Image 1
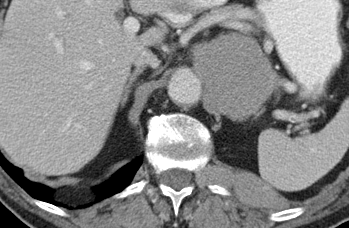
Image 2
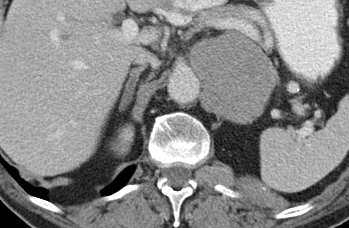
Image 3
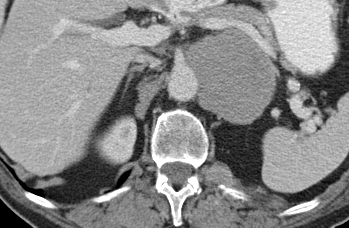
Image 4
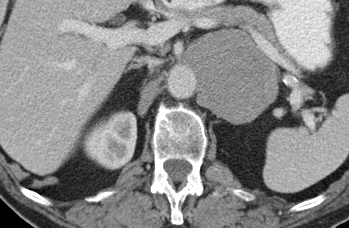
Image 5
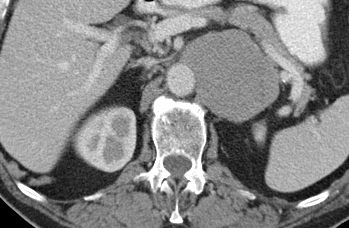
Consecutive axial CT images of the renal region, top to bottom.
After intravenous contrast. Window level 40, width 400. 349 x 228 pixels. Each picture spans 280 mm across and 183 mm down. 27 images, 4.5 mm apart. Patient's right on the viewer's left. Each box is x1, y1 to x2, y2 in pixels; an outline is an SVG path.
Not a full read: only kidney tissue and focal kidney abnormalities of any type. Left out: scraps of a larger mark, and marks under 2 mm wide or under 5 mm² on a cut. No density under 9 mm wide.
Right kidney: first seen on image 2. Left kidney: first seen on image 5. On image 5, right kidney x1=74 y1=105 x2=138 y2=174 and left kidney x1=251 y1=121 x2=268 y2=144.
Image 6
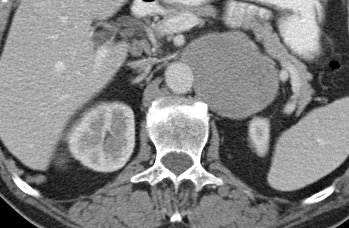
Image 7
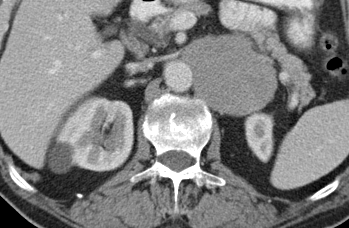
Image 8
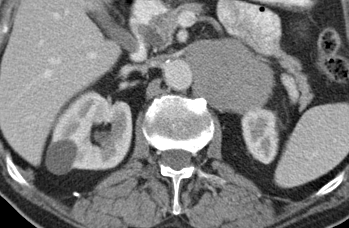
On image 8, right kidney outline M86 94H95L102 99H105L108 103L128 104L127 105L130 108L132 122L130 144L123 160L113 167L104 169L74 168L69 171L77 155V147L72 141L67 139L51 144L50 143L54 130L65 112L76 101Z and left kidney x1=240 y1=107 x2=280 y2=166. The right kidney shows a focal abnormality that goes on past image 8.
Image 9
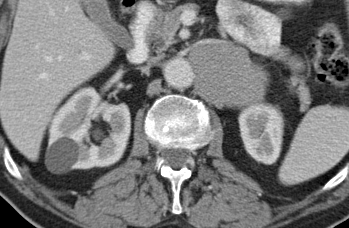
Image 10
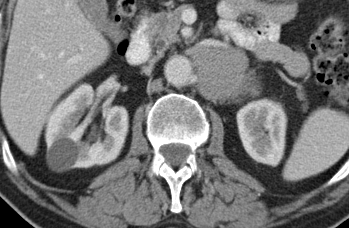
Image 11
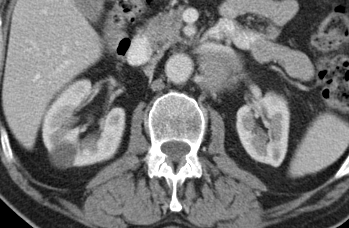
Image 9: right kidney outline M83 88H90L94 90L98 93L99 100L94 120H91L90 117V118V139L86 141L88 144H99L100 140L107 134L109 128L103 121L101 116L103 109L108 104H125L129 111L130 132L123 155L115 163L104 167L70 170L72 165L78 160L80 147L73 140L67 137L61 138L50 147L47 146V143L50 135V127L55 115L73 95Z and left kidney x1=237 y1=102 x2=285 y2=167. A focal abnormality on the right continues beyond image 11.
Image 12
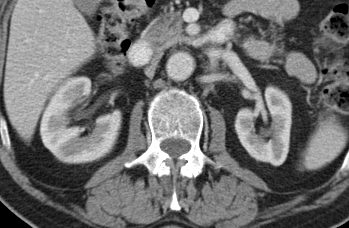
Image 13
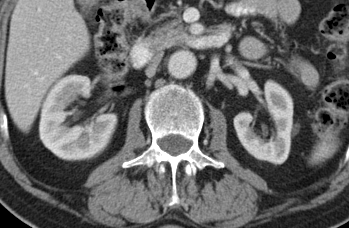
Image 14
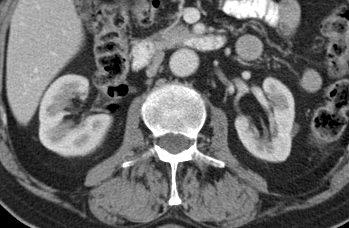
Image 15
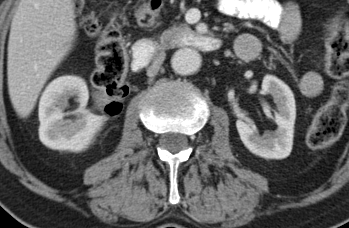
On image 12, right kidney x1=38 y1=74 x2=124 y2=165 and left kidney x1=233 y1=84 x2=293 y2=168. Focal abnormality of the right kidney, 31 by 26 mm, on images 6 to 12, widest on image 9 at x1=45 y1=136 x2=81 y2=174; mean about 10 HU, near water density, hypodense to the adjacent parenchyma (100 HU).
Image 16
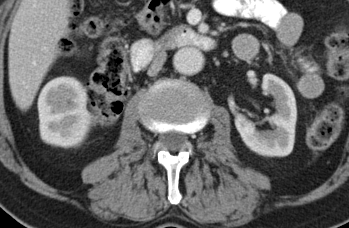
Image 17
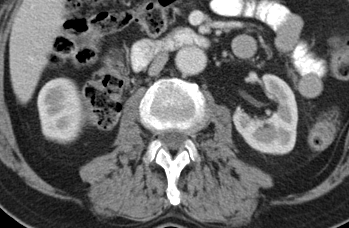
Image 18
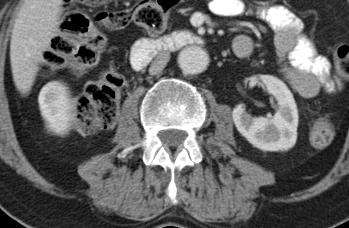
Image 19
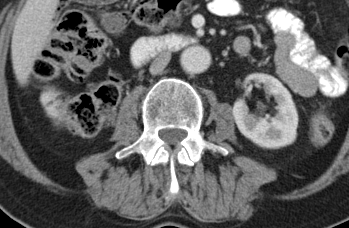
On image 16, right kidney x1=35 y1=75 x2=95 y2=149 and left kidney x1=233 y1=72 x2=299 y2=159. Images 16 to 19: no focal abnormality recorded. Right kidney: last seen on image 19.
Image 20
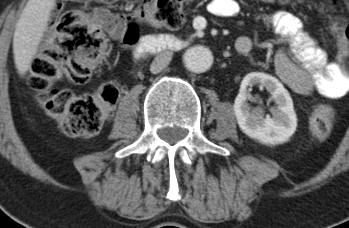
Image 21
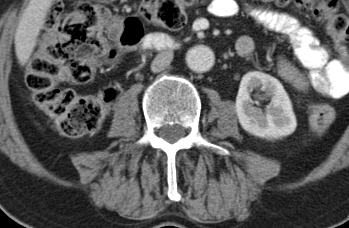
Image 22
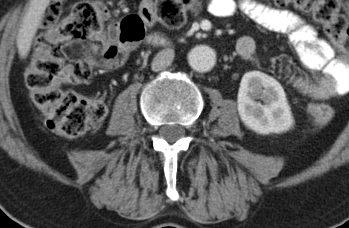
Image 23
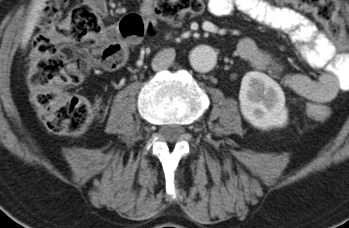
On image 21, left kidney x1=233 y1=69 x2=299 y2=142. No focal abnormality is marked on images 20 to 23.
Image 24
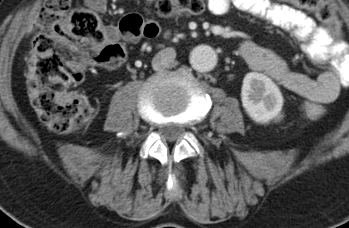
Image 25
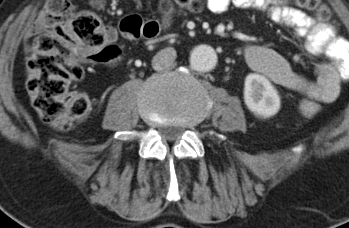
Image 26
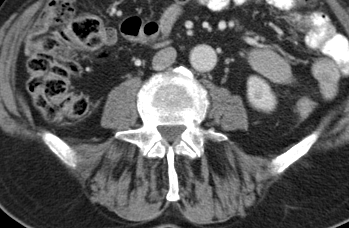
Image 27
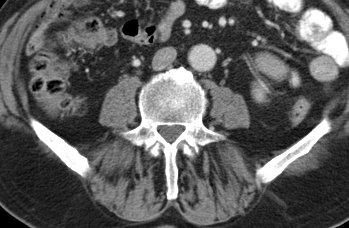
Image 26: left kidney x1=245 y1=73 x2=278 y2=114. Images 24 to 27: no focal abnormality recorded. Left kidney: last seen on image 27.
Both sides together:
Right kidney: about 150 mL of kidney tissue, one marked focal abnormality.
Left kidney: about 11 cm long, about 130 mL of kidney tissue, no marked focal abnormalities.